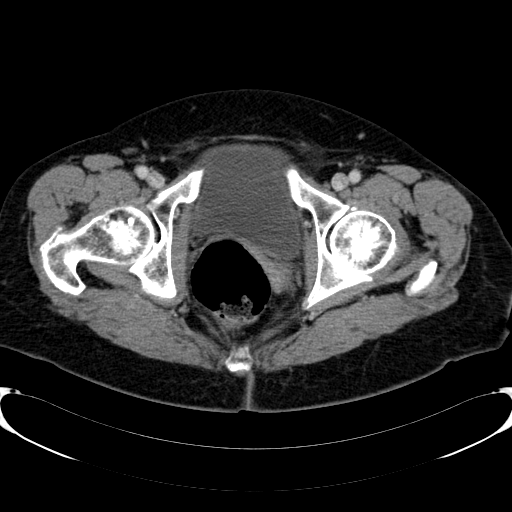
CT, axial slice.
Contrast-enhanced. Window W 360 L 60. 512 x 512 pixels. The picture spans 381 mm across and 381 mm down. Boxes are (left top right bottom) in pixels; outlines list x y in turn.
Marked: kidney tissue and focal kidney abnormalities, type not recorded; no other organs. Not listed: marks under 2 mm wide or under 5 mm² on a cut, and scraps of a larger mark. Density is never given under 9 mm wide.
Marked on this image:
This slice is roughly 14 cm below the level of the kidneys and shows no kidney.